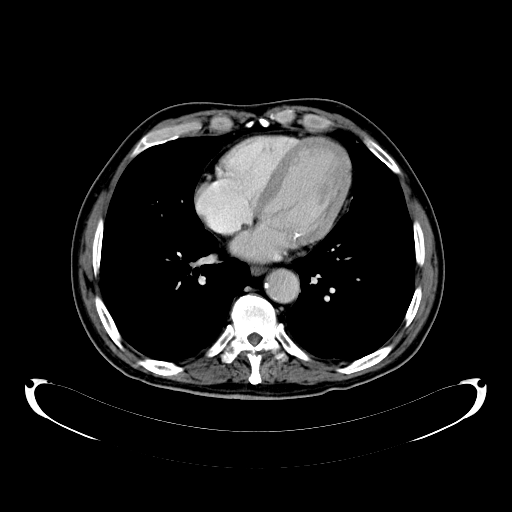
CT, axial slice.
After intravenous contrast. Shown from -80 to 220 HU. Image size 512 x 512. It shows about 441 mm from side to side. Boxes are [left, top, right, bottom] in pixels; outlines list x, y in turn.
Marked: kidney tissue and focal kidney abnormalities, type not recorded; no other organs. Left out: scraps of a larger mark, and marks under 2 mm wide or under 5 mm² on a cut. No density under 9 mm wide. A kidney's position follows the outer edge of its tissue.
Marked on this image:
No kidney is on this slice, which lies about 8 cm above the level of the kidneys.